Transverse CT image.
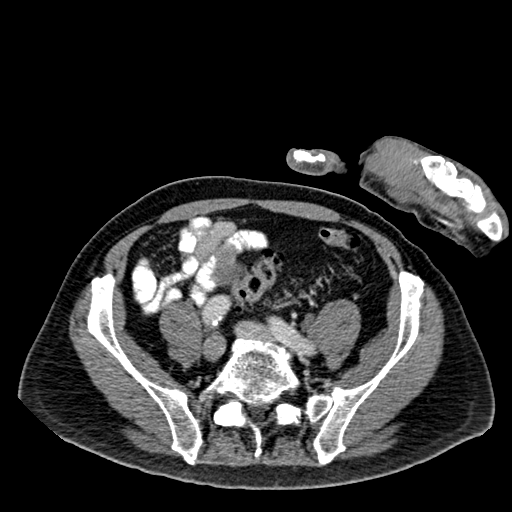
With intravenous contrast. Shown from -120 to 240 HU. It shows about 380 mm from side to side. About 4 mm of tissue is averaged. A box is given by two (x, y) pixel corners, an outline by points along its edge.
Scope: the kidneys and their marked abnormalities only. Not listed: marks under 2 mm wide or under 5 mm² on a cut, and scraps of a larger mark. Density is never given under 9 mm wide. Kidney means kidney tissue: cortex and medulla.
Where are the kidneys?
The slice lies below the level of the kidney, by roughly 5 cm; no kidney tissue is cut.
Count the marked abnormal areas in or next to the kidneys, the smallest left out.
None.